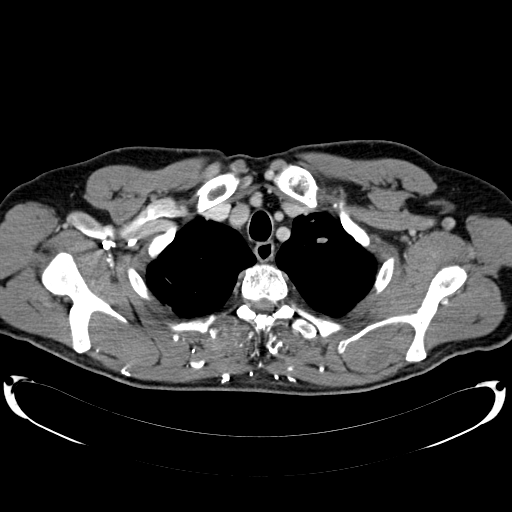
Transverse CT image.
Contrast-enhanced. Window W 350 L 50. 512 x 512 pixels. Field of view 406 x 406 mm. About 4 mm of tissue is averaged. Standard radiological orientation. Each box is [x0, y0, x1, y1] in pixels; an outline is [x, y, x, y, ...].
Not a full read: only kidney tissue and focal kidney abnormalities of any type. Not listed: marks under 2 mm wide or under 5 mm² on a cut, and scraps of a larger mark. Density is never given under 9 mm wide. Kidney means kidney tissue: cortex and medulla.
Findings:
The slice lies above the level of the kidneys, by about 27 cm; no kidney tissue is cut.